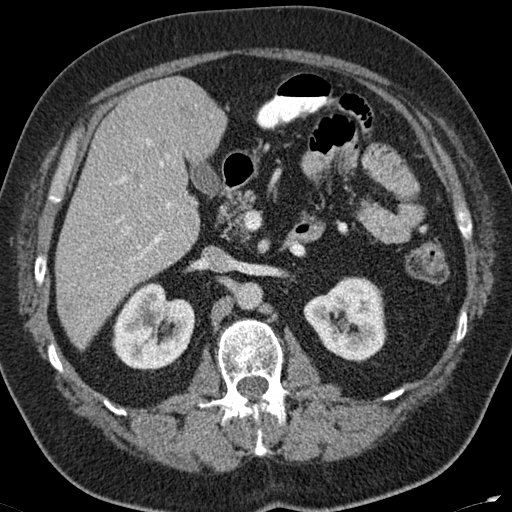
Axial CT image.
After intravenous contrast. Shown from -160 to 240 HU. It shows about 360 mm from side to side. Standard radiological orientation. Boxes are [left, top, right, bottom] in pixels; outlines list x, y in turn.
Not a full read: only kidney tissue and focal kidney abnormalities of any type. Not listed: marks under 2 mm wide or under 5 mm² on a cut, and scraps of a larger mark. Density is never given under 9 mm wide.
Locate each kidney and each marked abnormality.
Right kidney tissue: [112, 282, 197, 372]. Left kidney tissue: [302, 275, 387, 362].
The left kidney shows no marked focal lesion here.